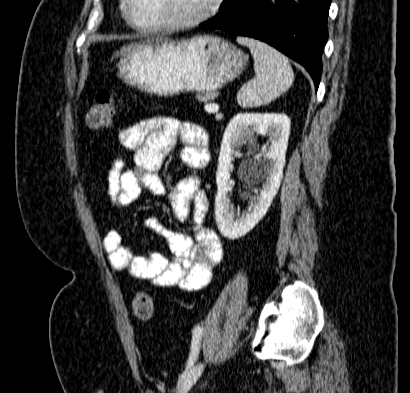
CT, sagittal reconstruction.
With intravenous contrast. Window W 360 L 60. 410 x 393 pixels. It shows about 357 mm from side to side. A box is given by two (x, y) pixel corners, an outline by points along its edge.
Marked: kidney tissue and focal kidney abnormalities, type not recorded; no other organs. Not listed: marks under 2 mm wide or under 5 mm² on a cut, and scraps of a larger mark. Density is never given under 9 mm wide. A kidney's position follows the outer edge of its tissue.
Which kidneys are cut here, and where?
The left renal parenchyma is at (214, 110)-(293, 241).
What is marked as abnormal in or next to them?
Area marked in the left renal sinus, outline (248, 150) (256, 150) (252, 156) (259, 160) (266, 160) (268, 165) (264, 168) (262, 172) (264, 177) (259, 181) (258, 184) (255, 186) (252, 186) (250, 188) (244, 188) (242, 186) (244, 183) (244, 182) (241, 179) (241, 177) (238, 175) (240, 172) (238, 170) (238, 167) (240, 167) (241, 164) (244, 162) (243, 162) (245, 159) (244, 155) (246, 154); possibly part of the collecting system rather than a lesion; mean about 10 HU, hypodense to the adjacent parenchyma (75 HU).